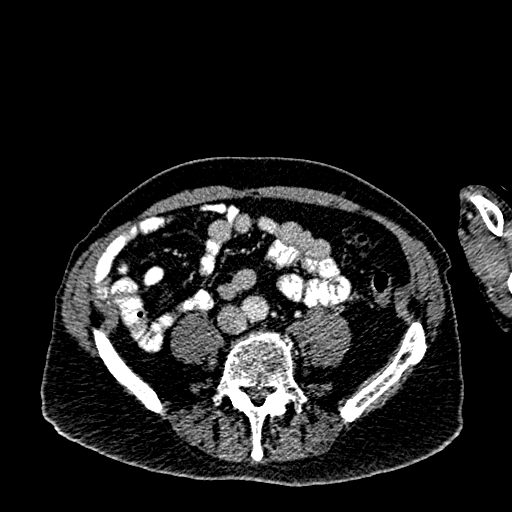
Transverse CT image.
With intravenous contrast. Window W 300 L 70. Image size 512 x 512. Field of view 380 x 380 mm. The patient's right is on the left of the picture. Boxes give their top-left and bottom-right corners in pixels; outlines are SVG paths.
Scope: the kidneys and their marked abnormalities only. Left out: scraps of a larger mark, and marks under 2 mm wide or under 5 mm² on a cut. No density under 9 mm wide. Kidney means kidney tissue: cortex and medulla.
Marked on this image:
This slice is less than 3 cm below the level of the kidney and shows no kidney.